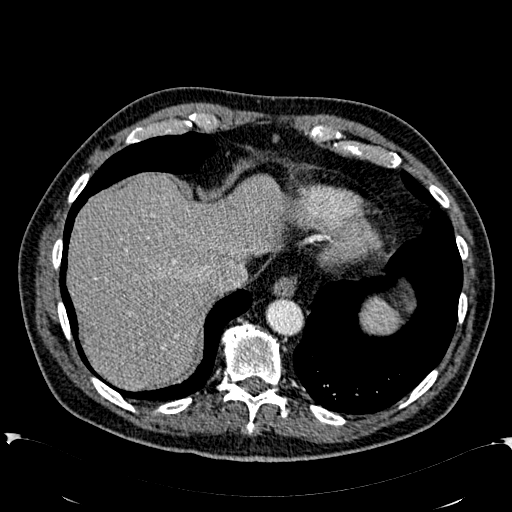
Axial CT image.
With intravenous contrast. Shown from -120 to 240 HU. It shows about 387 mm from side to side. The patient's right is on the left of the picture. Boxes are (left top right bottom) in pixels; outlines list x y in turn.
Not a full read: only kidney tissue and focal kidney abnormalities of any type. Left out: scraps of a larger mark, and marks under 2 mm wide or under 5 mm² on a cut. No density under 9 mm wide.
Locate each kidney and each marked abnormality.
The slice lies above the level of the kidneys, by roughly 3 cm; no kidney tissue is cut.